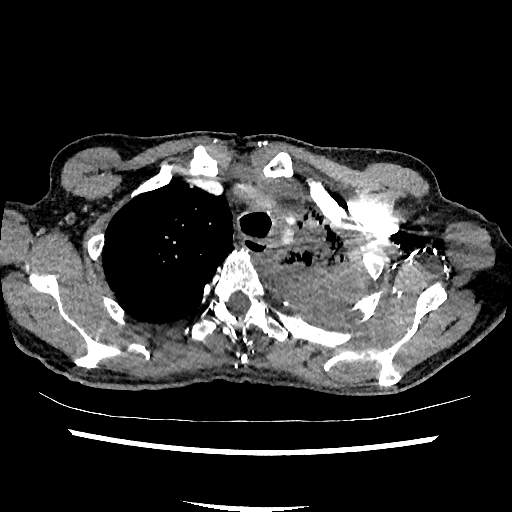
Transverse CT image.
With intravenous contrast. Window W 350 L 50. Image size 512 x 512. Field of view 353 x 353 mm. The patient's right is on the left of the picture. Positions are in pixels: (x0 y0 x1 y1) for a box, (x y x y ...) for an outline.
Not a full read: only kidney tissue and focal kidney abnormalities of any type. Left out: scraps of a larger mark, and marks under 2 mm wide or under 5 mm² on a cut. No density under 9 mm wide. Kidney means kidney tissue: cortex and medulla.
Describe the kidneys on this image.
This slice is roughly 20 cm above the level of the kidneys and shows no kidney.